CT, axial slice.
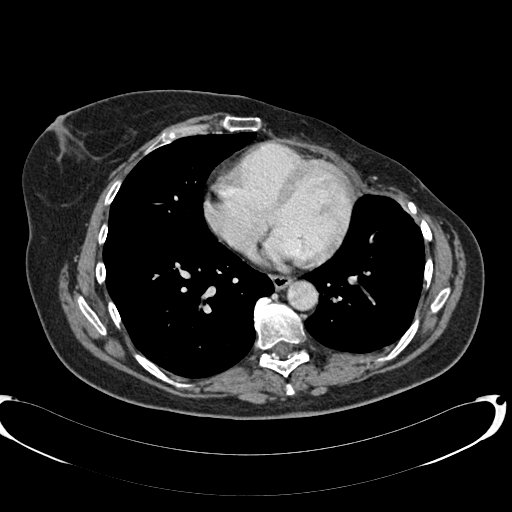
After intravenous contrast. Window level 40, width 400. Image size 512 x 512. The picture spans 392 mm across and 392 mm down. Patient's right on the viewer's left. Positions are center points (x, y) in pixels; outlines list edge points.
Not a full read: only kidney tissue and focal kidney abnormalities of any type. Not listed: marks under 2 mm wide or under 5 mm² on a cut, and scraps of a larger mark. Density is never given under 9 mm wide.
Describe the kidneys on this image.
The slice lies above the level of the kidneys, by roughly 9 cm; no kidney tissue is cut.